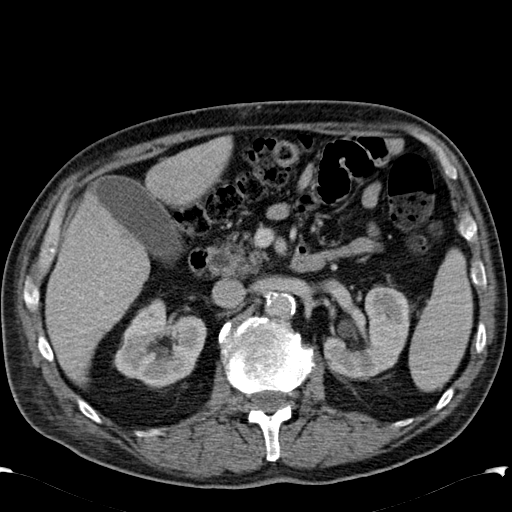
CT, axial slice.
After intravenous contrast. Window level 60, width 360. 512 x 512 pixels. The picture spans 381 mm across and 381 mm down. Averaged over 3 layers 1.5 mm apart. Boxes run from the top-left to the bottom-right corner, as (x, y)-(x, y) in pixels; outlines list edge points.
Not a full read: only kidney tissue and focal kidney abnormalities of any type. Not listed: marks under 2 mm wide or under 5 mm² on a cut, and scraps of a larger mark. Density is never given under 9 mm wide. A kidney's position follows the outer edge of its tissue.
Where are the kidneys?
Right kidney (113, 298)-(208, 390). Left kidney (321, 284)-(412, 380), at the level of its middle third.
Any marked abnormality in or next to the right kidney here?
No. No focal abnormality is marked in the right kidney on this image.
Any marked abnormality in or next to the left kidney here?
Yes. Focal abnormality of the left kidney, medial part, 5 x 5 mm, at (320, 334)-(329, 343).